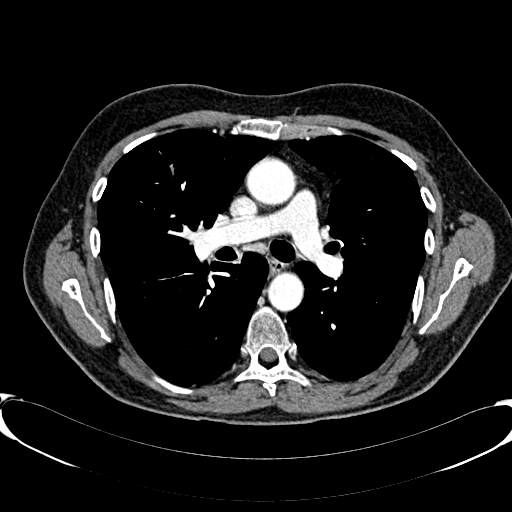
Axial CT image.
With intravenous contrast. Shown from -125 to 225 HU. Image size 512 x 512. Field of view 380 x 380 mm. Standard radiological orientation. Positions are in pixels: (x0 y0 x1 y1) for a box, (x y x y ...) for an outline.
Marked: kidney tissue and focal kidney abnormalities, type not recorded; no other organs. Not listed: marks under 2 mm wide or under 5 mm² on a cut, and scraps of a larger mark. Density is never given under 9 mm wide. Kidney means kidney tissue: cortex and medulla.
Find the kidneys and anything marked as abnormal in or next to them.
This slice is about 19 cm above the level of the kidneys and shows no kidney.